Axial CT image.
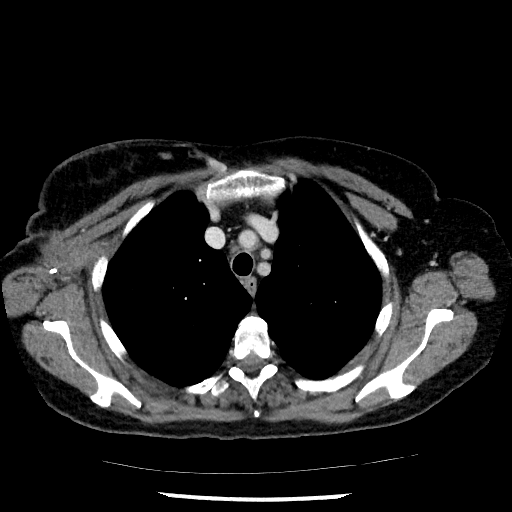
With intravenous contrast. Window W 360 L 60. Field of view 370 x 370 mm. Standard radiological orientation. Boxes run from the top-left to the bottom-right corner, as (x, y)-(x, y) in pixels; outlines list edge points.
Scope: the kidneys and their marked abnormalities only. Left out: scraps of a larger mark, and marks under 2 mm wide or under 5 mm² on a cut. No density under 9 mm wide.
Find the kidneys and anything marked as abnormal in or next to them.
This slice is roughly 23 cm above the level of the kidneys and shows no kidney.